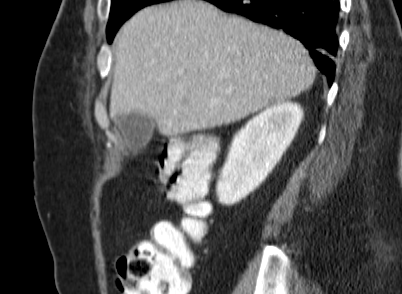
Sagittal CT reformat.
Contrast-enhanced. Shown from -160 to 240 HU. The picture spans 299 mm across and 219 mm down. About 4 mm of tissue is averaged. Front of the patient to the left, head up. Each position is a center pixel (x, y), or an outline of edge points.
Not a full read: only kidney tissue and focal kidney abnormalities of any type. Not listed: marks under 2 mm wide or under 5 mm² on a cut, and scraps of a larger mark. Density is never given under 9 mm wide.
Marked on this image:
Right kidney tissue: outline (279, 103) (296, 104) (300, 107) (303, 113) (302, 120) (292, 142) (281, 157) (281, 159) (274, 166) (260, 185) (239, 201) (230, 205) (223, 204) (219, 201) (218, 198) (218, 180) (235, 136) (255, 116) (267, 108).
No focal abnormality is marked in the right kidney on this image.